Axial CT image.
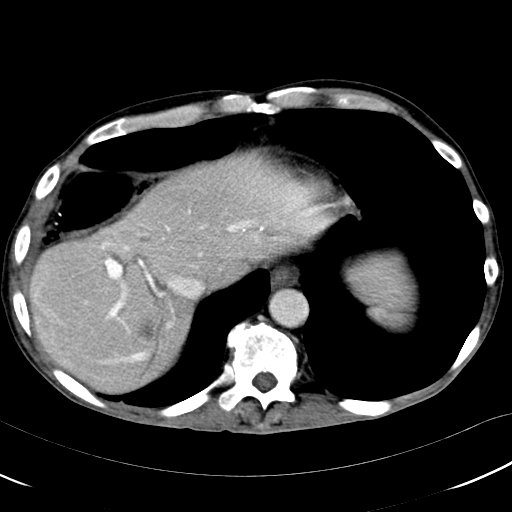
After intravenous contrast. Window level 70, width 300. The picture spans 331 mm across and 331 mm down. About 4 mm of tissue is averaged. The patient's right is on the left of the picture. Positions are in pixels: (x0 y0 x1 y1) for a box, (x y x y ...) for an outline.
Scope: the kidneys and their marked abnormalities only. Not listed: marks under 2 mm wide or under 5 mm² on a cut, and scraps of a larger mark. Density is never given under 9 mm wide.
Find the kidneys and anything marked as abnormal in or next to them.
This slice is less than 3 cm above the level of the kidneys and shows no kidney.